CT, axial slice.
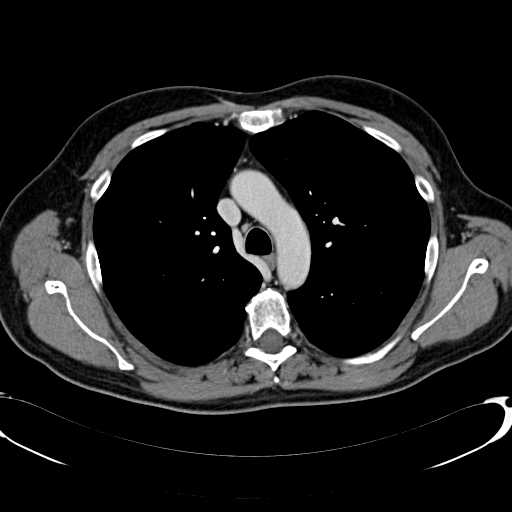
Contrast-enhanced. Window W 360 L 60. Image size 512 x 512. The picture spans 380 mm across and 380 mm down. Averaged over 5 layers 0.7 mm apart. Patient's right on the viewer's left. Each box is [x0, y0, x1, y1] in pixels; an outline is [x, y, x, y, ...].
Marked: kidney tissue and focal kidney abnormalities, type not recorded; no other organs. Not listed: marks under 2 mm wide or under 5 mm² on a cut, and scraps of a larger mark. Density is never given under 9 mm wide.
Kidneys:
This slice is about 16 cm above the level of the kidneys and shows no kidney.